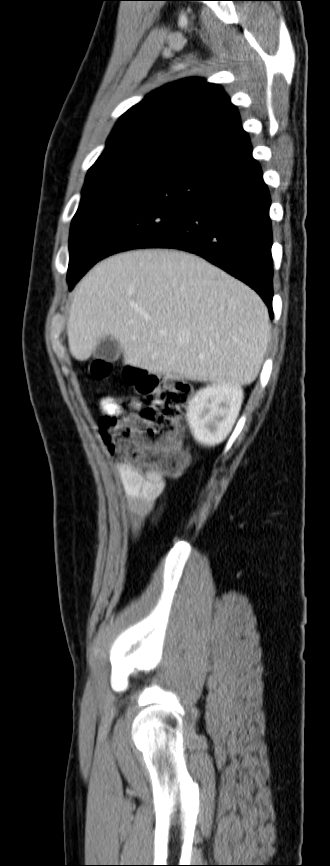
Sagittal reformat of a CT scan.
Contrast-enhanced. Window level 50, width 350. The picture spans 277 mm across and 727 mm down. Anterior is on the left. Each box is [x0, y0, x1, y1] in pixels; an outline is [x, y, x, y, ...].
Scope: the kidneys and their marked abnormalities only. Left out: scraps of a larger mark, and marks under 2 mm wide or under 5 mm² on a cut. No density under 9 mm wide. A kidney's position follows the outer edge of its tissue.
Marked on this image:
Right kidney tissue: outline [227, 382, 233, 385, 238, 385, 242, 388, 243, 400, 239, 414, 235, 419, 230, 433, 221, 443, 214, 446, 203, 446, 197, 442, 192, 434, 192, 431, 188, 426, 187, 404, 189, 399, 203, 388, 211, 384, 222, 384].
No lesion is recorded in the right kidney on this cut.